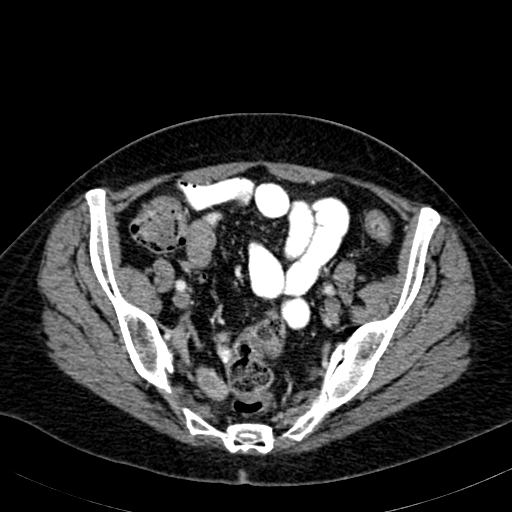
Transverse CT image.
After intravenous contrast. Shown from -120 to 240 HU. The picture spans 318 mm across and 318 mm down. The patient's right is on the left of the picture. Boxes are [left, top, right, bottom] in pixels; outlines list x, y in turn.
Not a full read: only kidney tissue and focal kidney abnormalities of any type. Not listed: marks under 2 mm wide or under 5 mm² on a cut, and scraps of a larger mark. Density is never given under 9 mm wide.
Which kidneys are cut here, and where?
The slice lies below the level of the kidneys, by about 12 cm; no kidney tissue is cut.
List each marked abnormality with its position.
None.